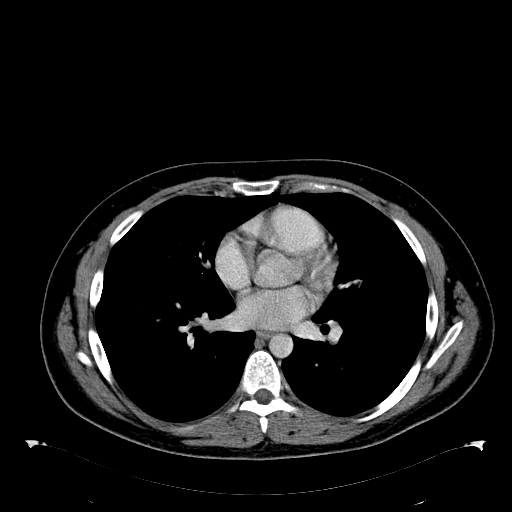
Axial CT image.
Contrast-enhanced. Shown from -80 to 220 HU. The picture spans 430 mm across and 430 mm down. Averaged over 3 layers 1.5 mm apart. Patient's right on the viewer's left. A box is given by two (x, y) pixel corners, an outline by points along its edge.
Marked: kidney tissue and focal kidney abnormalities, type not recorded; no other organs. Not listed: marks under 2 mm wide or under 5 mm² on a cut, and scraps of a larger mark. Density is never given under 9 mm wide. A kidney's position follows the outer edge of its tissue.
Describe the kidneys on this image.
The slice lies above the level of the kidneys, by about 13 cm; no kidney tissue is cut.